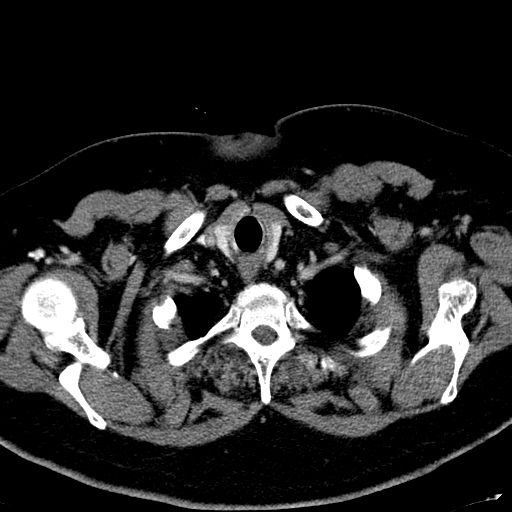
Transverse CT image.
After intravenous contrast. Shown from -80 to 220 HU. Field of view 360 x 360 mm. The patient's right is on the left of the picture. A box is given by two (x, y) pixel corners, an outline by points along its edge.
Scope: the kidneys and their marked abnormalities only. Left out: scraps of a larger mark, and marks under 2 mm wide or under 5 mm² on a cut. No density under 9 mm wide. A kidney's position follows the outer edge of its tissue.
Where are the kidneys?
This slice is about 26 cm above the level of the kidneys and shows no kidney.
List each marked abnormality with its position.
None.